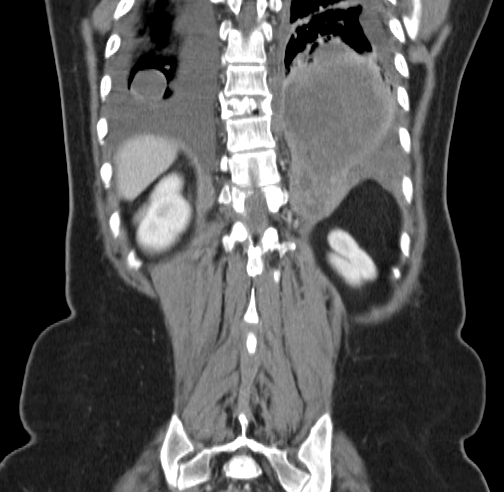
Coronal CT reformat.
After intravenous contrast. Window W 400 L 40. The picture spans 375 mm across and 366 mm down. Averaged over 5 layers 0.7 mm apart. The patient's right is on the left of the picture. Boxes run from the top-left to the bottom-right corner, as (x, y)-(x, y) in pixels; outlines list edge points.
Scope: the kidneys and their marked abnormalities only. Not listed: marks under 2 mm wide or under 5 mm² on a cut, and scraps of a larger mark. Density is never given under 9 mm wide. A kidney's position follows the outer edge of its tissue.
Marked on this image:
Right kidney tissue: outline (170, 175) (179, 175) (183, 178) (182, 195) (190, 204) (191, 212) (186, 223) (185, 231) (167, 250) (151, 250) (148, 248) (142, 248) (138, 245) (137, 235) (137, 225) (140, 222) (140, 216) (143, 214) (144, 210) (148, 208) (151, 201) (151, 195) (155, 192) (157, 186) (163, 178). Left kidney tissue: outline (334, 229) (344, 230) (348, 232) (354, 238) (359, 247) (372, 259) (376, 267) (376, 275) (373, 278) (370, 278) (364, 282) (349, 282) (334, 268) (330, 259) (332, 248) (328, 240) (329, 233).
No focal abnormality is marked in either kidney on this image.